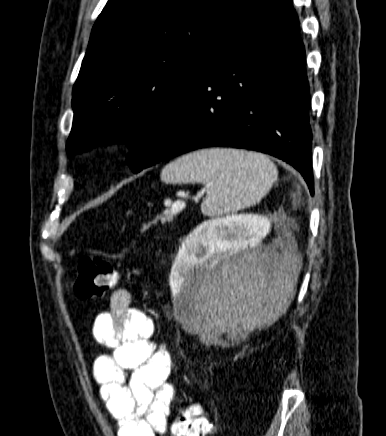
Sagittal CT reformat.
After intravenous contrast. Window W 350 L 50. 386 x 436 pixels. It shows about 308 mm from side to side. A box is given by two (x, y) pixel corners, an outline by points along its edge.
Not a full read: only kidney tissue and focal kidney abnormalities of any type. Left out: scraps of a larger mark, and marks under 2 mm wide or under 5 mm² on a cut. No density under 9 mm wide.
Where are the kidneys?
Left kidney tissue: outline (237, 214) (251, 214) (253, 216) (264, 216) (267, 218) (270, 224) (270, 229) (264, 240) (265, 244) (263, 246) (252, 246) (249, 250) (244, 250) (242, 252) (222, 252) (220, 256) (212, 256) (207, 258) (197, 267) (196, 271) (191, 272) (191, 276) (186, 277) (187, 279) (182, 283) (180, 287) (181, 293) (176, 297) (172, 297) (170, 272) (176, 254) (185, 238) (201, 223) (216, 220) (218, 218) (224, 218) (226, 216) (235, 216).
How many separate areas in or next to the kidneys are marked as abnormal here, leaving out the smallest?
Two.
11.3 x 7.4 cm focal lesion of the left kidney, outline (275, 237) (292, 237) (297, 245) (298, 252) (302, 256) (301, 270) (299, 272) (296, 283) (296, 291) (290, 306) (284, 314) (274, 323) (269, 325) (266, 323) (261, 323) (258, 326) (259, 328) (251, 330) (245, 335) (244, 338) (232, 340) (231, 345) (229, 346) (209, 346) (203, 344) (200, 340) (200, 337) (197, 334) (188, 332) (188, 330) (181, 325) (174, 310) (172, 299) (180, 292) (179, 288) (183, 280) (186, 279) (185, 276) (189, 276) (192, 270) (196, 270) (197, 265) (201, 261) (204, 261) (207, 257) (210, 257) (212, 255) (220, 255) (220, 252) (240, 252) (242, 250) (247, 250) (250, 246) (262, 246) (270, 242); about 55 HU inside, hypodense to the adjacent parenchyma (120 HU).
Focal lesion of the left kidney, 2.0 x 1.3 cm, at (272, 209)-(293, 234); mean about 20 HU.